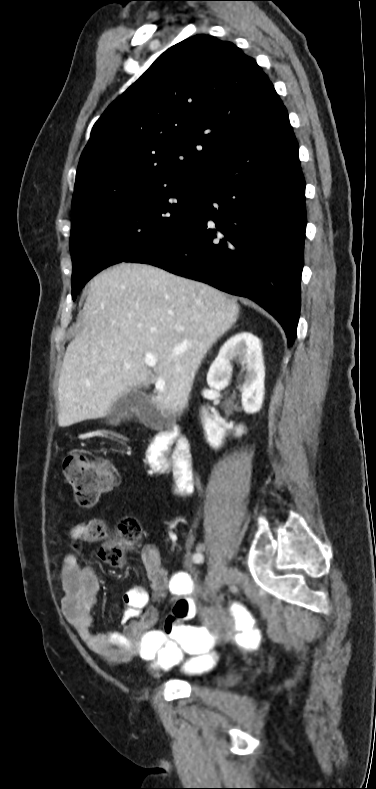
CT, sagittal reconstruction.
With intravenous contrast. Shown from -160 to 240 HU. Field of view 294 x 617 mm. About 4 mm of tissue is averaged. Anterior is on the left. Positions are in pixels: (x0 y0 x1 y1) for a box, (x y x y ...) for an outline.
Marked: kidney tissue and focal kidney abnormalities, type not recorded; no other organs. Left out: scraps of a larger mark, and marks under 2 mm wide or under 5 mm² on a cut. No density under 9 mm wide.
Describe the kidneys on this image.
Right kidney tissue: in two parts, outline (202 408 206 408 212 416 220 421 221 427 224 433 224 444 220 449 212 447 206 439 204 428 201 421 203 418 203 416 200 410) and outline (241 332 249 332 253 334 263 343 262 350 264 359 265 395 263 405 260 410 254 413 247 413 243 410 242 384 245 380 246 371 242 364 235 361 233 361 231 363 232 375 230 377 231 381 227 387 214 388 210 386 207 382 209 369 220 354 221 347 227 341).
The right kidney shows no marked lesion here.